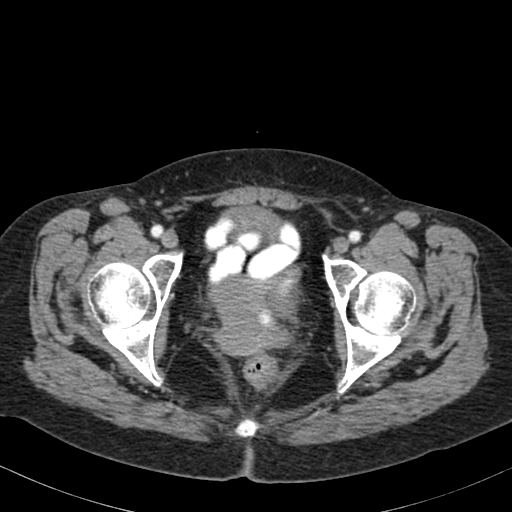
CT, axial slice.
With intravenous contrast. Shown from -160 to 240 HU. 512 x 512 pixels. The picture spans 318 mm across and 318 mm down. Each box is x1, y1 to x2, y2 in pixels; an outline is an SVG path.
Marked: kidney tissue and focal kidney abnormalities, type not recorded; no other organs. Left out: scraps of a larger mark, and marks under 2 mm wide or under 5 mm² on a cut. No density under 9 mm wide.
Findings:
No kidney is on this slice, which lies roughly 18 cm below the level of the kidneys.